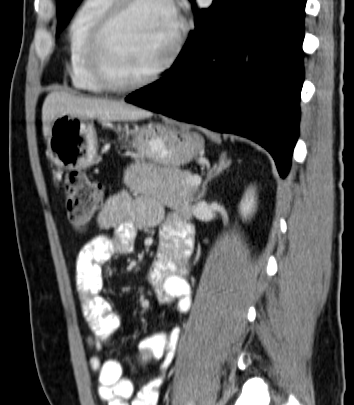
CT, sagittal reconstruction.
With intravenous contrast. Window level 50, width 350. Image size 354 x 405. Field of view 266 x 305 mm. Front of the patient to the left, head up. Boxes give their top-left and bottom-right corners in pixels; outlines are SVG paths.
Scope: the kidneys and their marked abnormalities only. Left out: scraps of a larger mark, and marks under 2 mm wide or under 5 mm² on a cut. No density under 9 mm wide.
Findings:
Left kidney tissue: x1=237 y1=185 x2=258 y2=219.
No focal abnormality is marked in the left kidney on this image.